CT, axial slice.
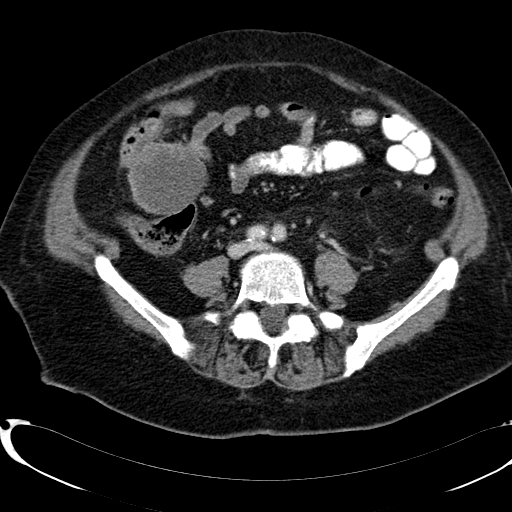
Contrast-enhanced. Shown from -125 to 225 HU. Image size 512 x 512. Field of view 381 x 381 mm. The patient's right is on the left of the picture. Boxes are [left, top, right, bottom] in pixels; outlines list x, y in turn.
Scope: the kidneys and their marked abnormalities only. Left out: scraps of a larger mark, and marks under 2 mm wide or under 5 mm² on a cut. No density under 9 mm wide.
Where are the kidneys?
The slice lies below the level of the kidneys, by less than 3 cm; no kidney tissue is cut.
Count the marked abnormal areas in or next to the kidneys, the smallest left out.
None.